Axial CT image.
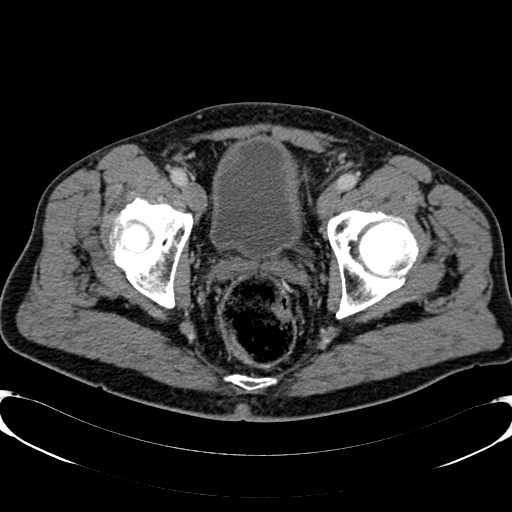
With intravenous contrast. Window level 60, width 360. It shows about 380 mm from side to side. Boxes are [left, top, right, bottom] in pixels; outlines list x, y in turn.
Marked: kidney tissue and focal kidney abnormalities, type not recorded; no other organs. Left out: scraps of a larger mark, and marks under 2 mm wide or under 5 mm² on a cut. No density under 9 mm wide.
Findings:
The slice lies below the level of the kidneys, by roughly 15 cm; no kidney tissue is cut.